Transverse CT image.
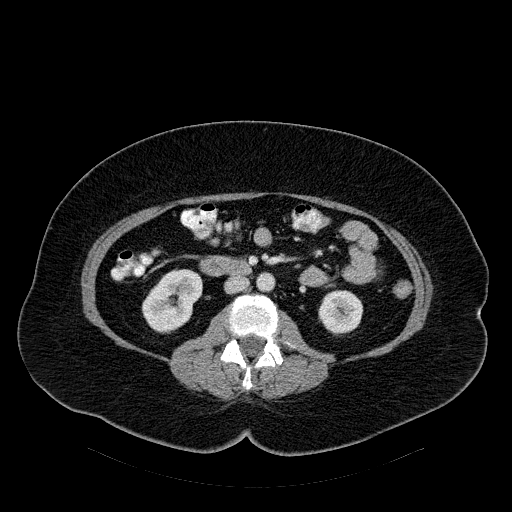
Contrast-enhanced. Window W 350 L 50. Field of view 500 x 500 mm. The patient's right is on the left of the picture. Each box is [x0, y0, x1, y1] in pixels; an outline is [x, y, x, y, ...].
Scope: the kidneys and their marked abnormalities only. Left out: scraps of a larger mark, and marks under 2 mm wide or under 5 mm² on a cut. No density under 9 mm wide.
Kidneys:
Right kidney [141, 268, 205, 333], at the level of its lower third. Left kidney tissue: [318, 290, 366, 336]; the slice crosses its lower third.
No focal abnormality is marked in either kidney on this image.